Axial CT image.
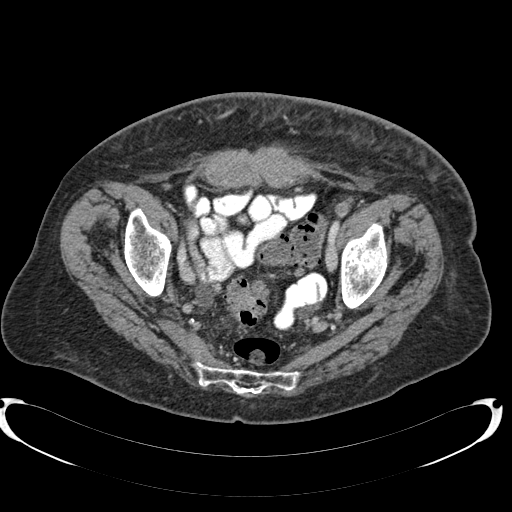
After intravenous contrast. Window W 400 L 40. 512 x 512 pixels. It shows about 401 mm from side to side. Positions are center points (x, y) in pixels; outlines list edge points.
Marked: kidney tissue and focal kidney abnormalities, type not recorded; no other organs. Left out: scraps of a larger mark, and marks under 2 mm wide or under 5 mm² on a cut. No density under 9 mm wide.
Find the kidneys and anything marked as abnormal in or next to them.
The slice lies below the level of the kidneys, by about 10 cm; no kidney tissue is cut.